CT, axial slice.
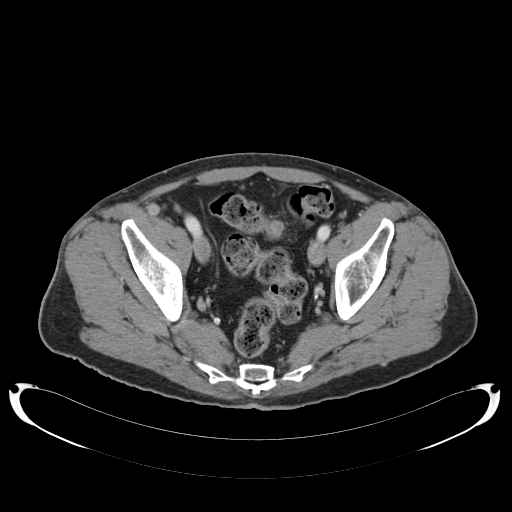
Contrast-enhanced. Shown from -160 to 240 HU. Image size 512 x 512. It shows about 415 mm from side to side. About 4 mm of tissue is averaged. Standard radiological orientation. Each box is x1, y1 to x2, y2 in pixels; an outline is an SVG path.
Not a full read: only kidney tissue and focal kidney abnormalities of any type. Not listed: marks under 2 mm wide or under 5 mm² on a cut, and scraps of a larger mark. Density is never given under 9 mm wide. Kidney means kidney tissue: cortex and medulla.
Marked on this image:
This slice is roughly 13 cm below the level of the kidneys and shows no kidney.